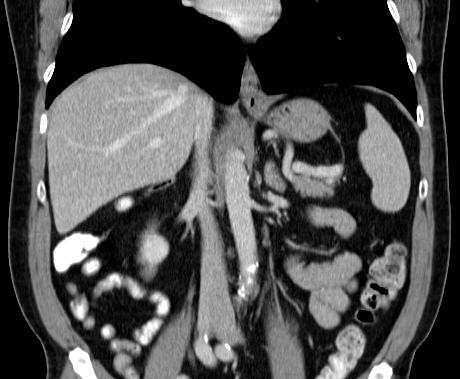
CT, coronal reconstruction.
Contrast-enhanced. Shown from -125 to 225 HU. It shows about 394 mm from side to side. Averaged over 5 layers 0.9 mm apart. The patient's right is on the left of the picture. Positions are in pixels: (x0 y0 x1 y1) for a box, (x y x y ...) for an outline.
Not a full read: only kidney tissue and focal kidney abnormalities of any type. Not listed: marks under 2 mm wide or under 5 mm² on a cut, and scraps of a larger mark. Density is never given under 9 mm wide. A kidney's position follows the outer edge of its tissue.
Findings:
The right renal parenchyma is at (137 226 170 276). No left kidney on this image.
No focal abnormality is recorded in the right kidney on this cut.